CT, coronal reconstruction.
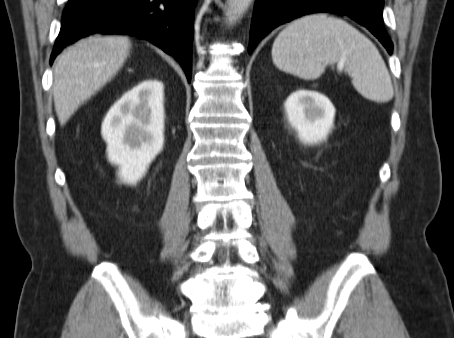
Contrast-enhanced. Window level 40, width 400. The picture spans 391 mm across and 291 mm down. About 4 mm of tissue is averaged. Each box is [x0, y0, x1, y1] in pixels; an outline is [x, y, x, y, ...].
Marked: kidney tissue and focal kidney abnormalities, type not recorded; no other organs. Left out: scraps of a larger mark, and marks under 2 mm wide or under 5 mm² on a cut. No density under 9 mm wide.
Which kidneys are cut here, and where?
Right kidney [100, 76, 167, 187]. Left kidney tissue: [282, 87, 337, 147].
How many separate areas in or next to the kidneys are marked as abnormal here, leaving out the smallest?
None.
No abnormality is recorded in either kidney on this cut.